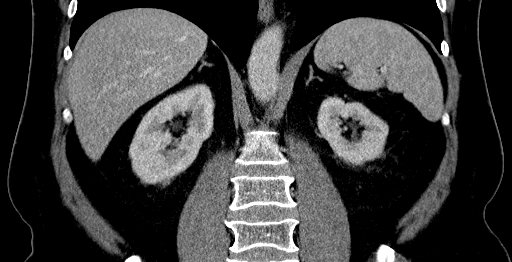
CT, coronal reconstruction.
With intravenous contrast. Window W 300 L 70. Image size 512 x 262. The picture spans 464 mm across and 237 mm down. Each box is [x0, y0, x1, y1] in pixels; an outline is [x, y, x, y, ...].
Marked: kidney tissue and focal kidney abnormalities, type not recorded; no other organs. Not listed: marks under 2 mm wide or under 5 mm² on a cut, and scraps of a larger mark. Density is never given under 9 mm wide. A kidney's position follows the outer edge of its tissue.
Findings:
Right kidney [127, 82, 215, 186]. Left kidney tissue: [316, 95, 391, 167].
No focal abnormality is marked in either kidney on this image.